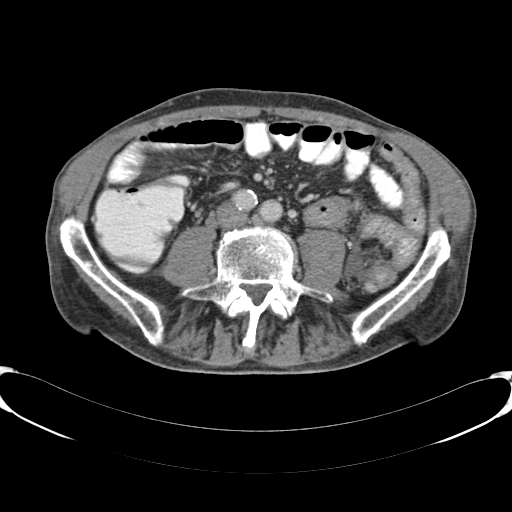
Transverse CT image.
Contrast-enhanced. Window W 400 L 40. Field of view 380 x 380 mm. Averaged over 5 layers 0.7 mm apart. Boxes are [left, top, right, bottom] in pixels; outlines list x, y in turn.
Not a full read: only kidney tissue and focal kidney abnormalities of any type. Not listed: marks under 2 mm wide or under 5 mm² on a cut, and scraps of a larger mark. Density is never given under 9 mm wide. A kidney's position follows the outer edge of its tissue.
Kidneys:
This slice is roughly 6 cm below the level of the kidneys and shows no kidney.